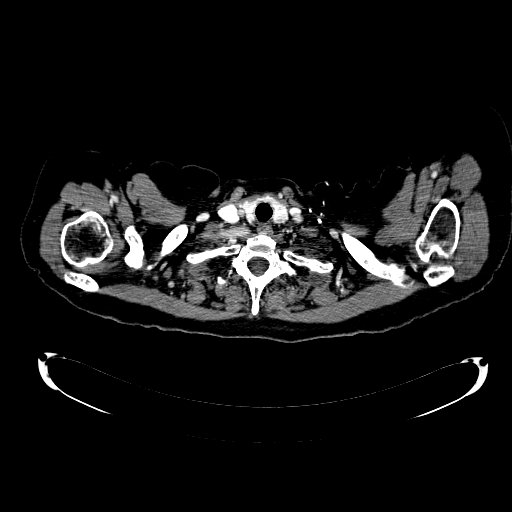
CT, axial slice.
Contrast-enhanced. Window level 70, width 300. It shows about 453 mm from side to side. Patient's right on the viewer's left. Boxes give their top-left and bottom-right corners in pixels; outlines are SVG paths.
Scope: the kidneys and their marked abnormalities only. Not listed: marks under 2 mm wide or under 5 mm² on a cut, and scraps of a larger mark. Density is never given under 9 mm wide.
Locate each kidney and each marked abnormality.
This slice is roughly 27 cm above the level of the kidneys and shows no kidney.